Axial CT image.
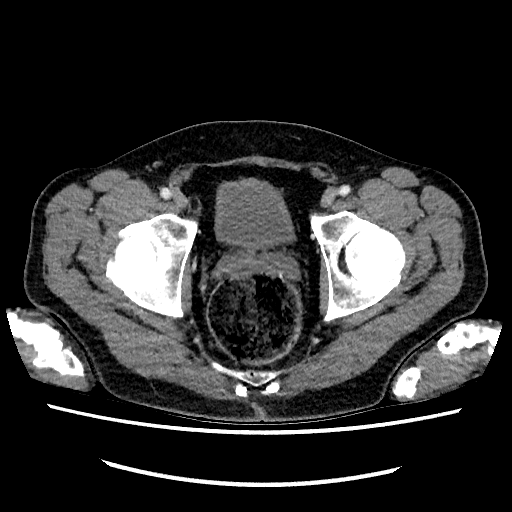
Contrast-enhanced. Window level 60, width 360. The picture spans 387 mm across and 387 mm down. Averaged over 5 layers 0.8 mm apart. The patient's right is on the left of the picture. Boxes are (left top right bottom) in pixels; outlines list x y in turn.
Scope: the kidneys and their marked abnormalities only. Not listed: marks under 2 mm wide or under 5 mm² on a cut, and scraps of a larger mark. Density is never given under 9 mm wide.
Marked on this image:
This slice is roughly 17 cm below the level of the kidney and shows no kidney.